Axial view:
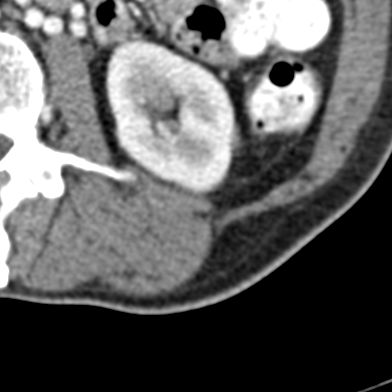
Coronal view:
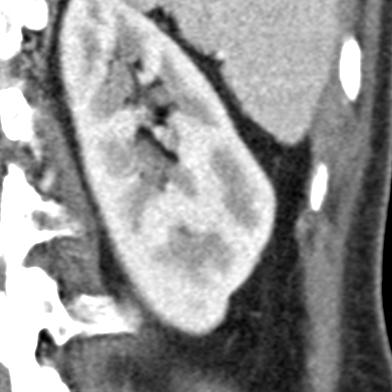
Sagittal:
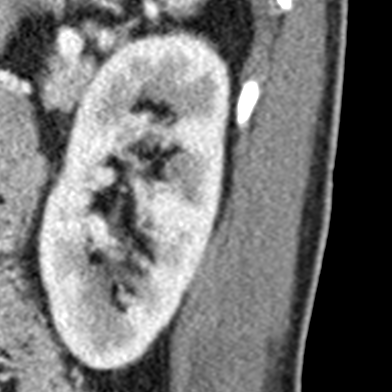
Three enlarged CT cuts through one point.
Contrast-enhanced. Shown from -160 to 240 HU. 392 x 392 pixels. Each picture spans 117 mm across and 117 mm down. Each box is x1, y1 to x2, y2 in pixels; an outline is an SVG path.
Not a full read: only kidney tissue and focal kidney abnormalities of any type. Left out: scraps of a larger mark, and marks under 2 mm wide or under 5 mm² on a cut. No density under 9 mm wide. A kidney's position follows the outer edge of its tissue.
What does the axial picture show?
Left kidney tissue: x1=104 y1=36 x2=243 y2=199; the slice crosses its lower pole.
The left kidney shows no marked lesion here.
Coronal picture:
Left kidney x1=59 y1=0 x2=279 y2=335.
The left kidney shows no marked lesion here.
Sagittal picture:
Left kidney tissue: x1=34 y1=27 x2=235 y2=374.
No lesion is recorded in the left kidney on this cut.